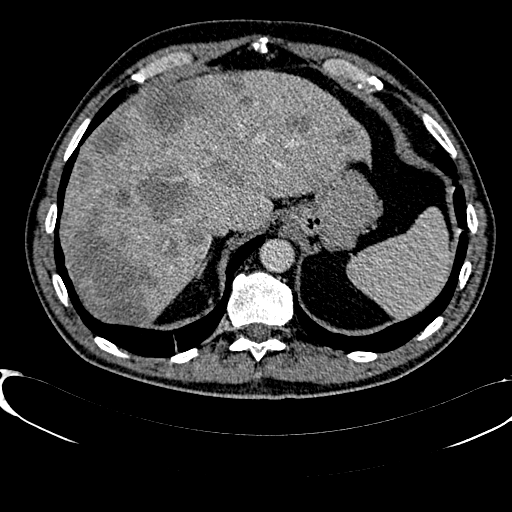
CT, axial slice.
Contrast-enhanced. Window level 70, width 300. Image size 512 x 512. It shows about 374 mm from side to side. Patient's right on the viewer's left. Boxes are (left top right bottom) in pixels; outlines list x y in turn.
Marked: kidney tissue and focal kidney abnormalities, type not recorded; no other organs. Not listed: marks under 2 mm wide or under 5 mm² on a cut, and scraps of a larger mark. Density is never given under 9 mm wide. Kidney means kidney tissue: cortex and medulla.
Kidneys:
No kidney is on this slice, which lies less than 3 cm above the level of the kidneys.